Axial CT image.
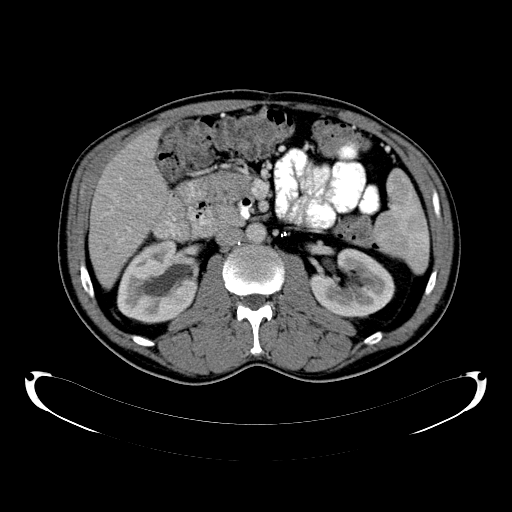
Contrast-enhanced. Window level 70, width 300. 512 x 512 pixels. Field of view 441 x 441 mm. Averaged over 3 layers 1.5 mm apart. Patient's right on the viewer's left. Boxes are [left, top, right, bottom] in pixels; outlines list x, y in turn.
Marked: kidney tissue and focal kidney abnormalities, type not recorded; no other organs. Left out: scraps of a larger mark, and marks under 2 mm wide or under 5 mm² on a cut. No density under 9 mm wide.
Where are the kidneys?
Right kidney tissue: outline [165, 241, 172, 241, 175, 245, 175, 252, 174, 257, 172, 255, 172, 256, 171, 267, 163, 275, 150, 281, 146, 285, 145, 290, 149, 294, 164, 296, 168, 294, 183, 278, 193, 277, 196, 279, 196, 292, 194, 300, 177, 317, 165, 322, 141, 322, 136, 319, 130, 318, 126, 316, 118, 308, 118, 293, 122, 277, 130, 262, 147, 246, 158, 244], at the level of its middle third. Left kidney tissue: outline [346, 248, 352, 248, 353, 250, 360, 251, 369, 255, 371, 258, 377, 261, 391, 275, 392, 279, 394, 280, 395, 291, 394, 296, 392, 297, 390, 302, 381, 310, 366, 317, 342, 317, 336, 315, 335, 313, 323, 307, 318, 302, 312, 291, 311, 277, 317, 274, 324, 274, 328, 277, 331, 277, 342, 288, 345, 286, 349, 279, 355, 277, 354, 280, 357, 283, 361, 283, 359, 280, 360, 277, 355, 272, 352, 271, 351, 273, 346, 273, 343, 269, 340, 268, 338, 264, 338, 257, 340, 252, 345, 250], at the level of its middle third.
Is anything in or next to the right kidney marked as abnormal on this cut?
No. No focal lesion is recorded in the right kidney on this cut.
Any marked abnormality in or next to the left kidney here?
No. The left kidney shows no marked focal lesion here.